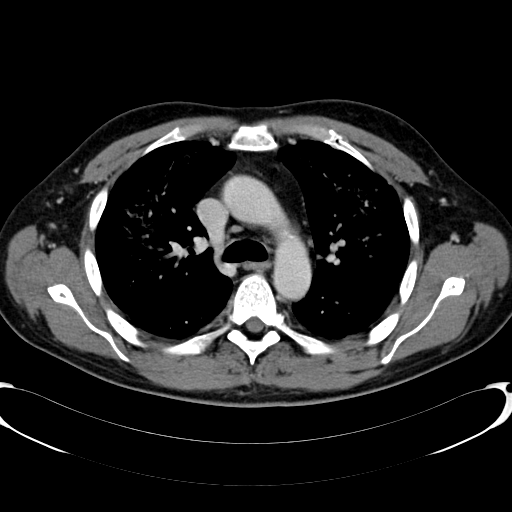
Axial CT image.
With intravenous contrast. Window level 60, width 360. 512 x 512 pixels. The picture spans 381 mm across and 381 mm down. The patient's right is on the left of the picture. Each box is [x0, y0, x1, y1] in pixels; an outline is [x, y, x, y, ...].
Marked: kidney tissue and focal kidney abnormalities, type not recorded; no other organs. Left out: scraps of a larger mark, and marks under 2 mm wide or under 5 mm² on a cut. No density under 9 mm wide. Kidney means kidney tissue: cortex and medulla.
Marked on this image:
The slice lies above the level of the kidneys, by about 16 cm; no kidney tissue is cut.